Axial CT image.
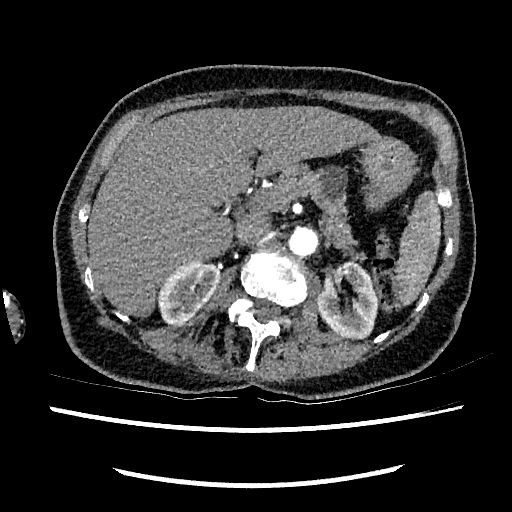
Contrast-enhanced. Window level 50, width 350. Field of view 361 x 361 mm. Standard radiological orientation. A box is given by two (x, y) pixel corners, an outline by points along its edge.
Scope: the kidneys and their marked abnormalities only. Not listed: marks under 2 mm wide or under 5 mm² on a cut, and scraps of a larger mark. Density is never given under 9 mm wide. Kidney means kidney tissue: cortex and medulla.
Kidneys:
Right kidney tissue: (157, 261)-(222, 327), cut through its upper pole. Left kidney (316, 261)-(379, 339).
No focal abnormality is marked in either kidney on this image.